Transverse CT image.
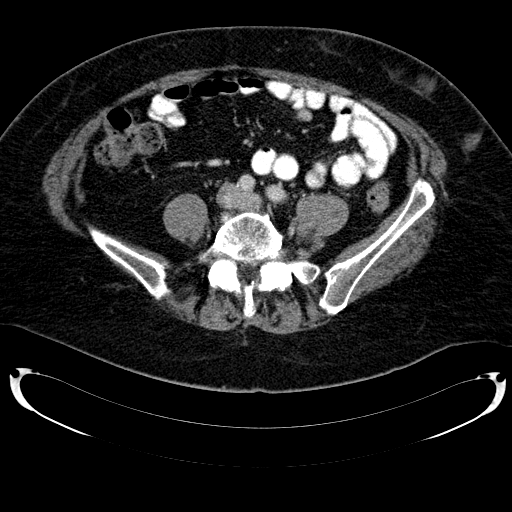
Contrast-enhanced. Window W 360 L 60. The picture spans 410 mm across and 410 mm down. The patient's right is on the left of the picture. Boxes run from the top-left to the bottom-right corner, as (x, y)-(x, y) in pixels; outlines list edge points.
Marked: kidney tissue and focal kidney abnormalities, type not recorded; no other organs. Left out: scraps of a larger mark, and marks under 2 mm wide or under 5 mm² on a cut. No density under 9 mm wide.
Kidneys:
The slice lies below the level of the kidney, by less than 3 cm; no kidney tissue is cut.